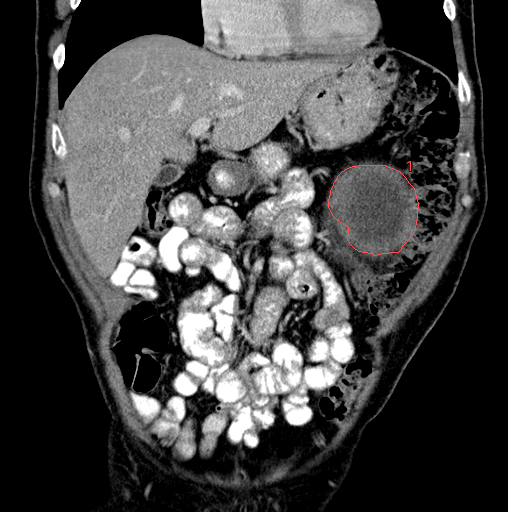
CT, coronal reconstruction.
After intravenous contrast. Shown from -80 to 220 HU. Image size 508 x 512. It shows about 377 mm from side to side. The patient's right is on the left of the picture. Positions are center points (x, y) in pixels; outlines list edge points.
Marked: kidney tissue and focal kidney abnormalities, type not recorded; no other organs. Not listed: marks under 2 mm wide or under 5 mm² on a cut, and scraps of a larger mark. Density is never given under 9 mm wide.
No right kidney on this image. Left kidney tissue: outline (328, 210) (332, 211) (337, 218) (351, 228) (349, 236) (349, 239) (351, 245) (348, 245) (341, 241) (333, 233) (327, 222).
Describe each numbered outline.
1. 7.1 x 6.1 cm focal abnormality of the left kidney, mean about 30 HU.